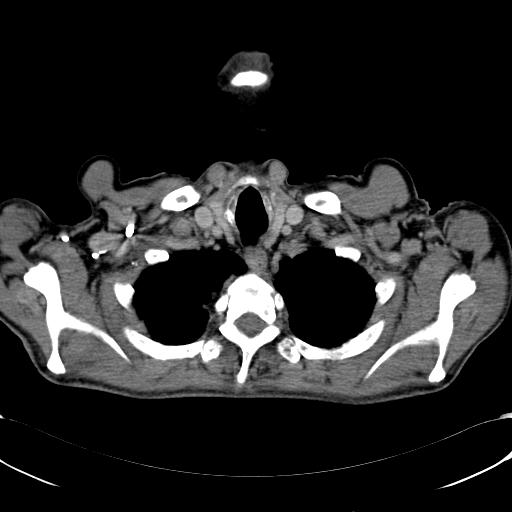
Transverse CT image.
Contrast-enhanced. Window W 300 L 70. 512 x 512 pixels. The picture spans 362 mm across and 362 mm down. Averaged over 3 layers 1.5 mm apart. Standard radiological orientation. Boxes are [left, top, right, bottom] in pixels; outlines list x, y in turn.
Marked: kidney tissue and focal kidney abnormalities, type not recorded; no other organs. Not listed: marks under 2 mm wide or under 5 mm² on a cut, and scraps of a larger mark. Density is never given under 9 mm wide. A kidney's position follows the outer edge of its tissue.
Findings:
The slice lies above the level of the kidneys, by about 27 cm; no kidney tissue is cut.